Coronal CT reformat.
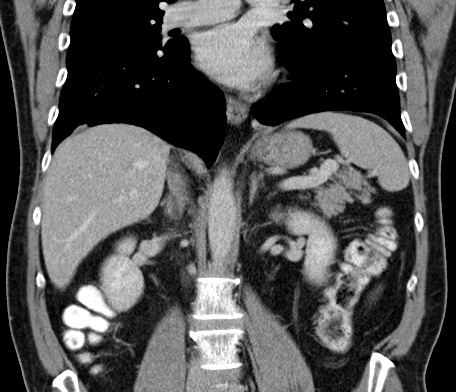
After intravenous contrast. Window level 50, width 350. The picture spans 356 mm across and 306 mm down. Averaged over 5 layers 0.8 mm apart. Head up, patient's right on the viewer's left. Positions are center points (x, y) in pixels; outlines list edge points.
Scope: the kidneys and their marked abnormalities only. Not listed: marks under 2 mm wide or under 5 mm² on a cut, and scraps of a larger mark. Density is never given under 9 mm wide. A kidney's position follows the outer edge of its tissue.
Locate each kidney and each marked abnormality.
Right kidney tissue: outline (125, 238) (132, 238) (135, 240) (129, 256) (135, 261) (135, 265) (139, 268) (142, 273) (143, 288) (136, 302) (126, 310) (119, 311) (112, 306) (108, 297) (104, 294) (104, 283) (102, 277) (106, 260) (117, 249) (121, 241). Left kidney tissue: outline (296, 212) (304, 212) (313, 215) (324, 222) (330, 229) (336, 242) (334, 257) (329, 264) (328, 270) (325, 274) (324, 282) (311, 282) (307, 273) (304, 270) (308, 255) (306, 250) (308, 237) (306, 235) (295, 234) (288, 228) (286, 224) (286, 220) (290, 214).
No abnormality is recorded in either kidney on this cut.